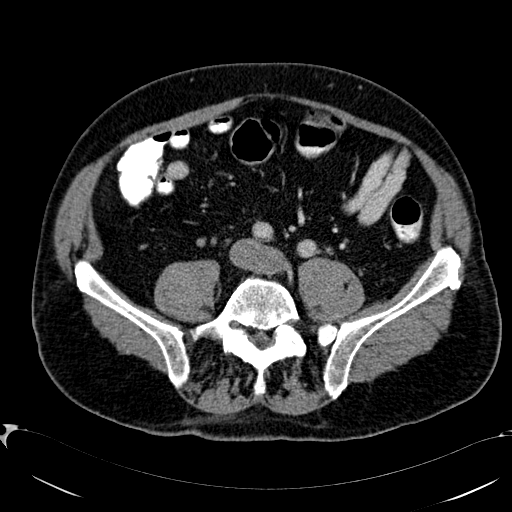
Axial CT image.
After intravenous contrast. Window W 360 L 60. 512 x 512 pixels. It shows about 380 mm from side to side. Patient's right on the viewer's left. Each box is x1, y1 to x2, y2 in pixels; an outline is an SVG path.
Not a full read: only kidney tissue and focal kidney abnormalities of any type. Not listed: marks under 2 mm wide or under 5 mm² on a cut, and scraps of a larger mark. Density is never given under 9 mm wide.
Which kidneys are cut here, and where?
No kidney is on this slice, which lies about 6 cm below the level of the kidney.
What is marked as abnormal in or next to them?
None.